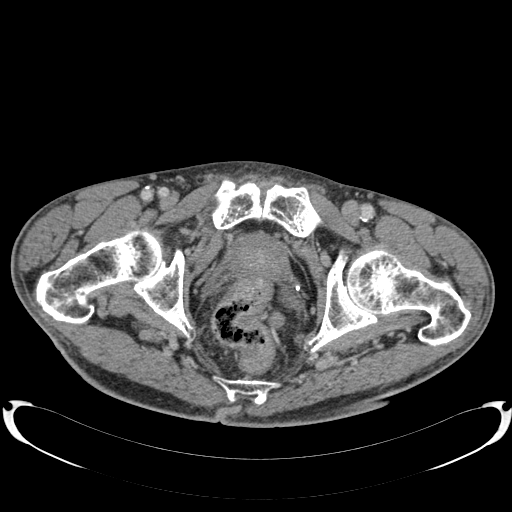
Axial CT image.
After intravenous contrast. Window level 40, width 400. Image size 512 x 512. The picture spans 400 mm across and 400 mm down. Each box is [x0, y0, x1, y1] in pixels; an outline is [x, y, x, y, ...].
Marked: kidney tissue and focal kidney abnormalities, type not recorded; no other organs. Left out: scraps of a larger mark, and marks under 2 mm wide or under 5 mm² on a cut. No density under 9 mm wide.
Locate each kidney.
This slice is about 16 cm below the level of the kidneys and shows no kidney.
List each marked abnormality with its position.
None.